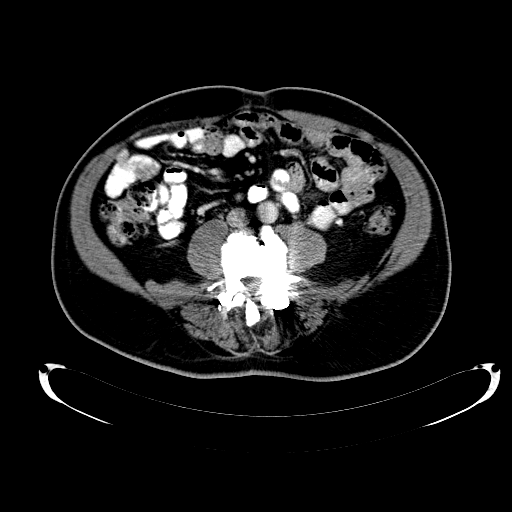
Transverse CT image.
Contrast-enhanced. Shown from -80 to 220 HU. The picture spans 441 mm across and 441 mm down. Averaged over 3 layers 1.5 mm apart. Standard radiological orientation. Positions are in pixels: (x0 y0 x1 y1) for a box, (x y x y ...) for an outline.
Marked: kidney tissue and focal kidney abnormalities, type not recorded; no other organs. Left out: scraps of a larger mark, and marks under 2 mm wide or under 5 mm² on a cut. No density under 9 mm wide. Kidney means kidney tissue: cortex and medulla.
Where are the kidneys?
No kidney is on this slice, which lies less than 3 cm below the level of the kidneys.
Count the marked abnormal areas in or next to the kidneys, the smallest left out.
None.